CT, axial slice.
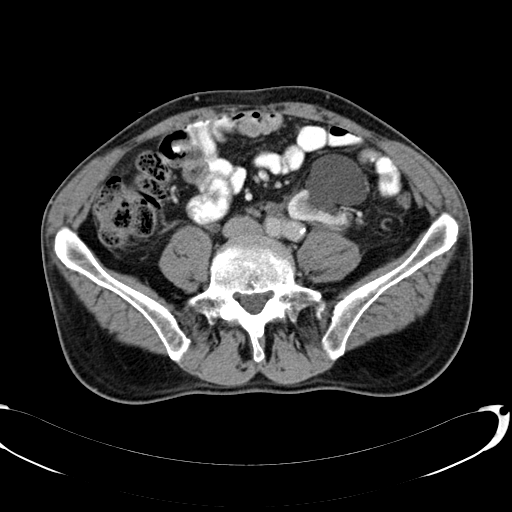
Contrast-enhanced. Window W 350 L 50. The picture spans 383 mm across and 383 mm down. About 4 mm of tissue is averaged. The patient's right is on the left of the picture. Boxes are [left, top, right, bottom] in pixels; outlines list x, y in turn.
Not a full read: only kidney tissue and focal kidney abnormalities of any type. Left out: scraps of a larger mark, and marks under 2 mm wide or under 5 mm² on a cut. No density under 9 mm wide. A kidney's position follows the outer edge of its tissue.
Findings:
The right kidney ends at about this level. Left kidney tissue: [287, 188, 356, 230].
| Finding | Site and notes | Size | Density | Location |
|---|---|---|---|---|
| abnormality, left kidney | under 5 mm on this cut | - | - | [346, 214, 354, 222] |